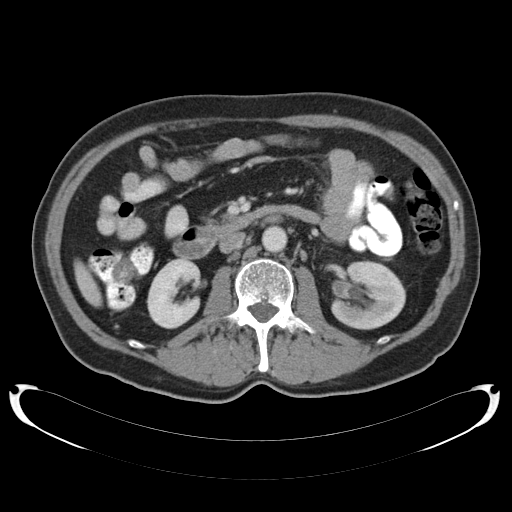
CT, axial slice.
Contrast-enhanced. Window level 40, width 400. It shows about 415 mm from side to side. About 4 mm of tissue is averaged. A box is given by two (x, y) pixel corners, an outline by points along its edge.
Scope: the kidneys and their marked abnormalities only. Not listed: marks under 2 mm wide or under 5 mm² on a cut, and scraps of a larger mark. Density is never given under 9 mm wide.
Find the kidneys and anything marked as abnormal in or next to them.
Right kidney tissue: (146, 257)-(202, 331). Left kidney tissue: outline (365, 260) (385, 265) (397, 276) (398, 279) (401, 281) (402, 285) (405, 287) (406, 302) (401, 312) (391, 322) (378, 328) (362, 330) (359, 328) (350, 327) (347, 324) (339, 321) (333, 315) (332, 303) (336, 300) (341, 300) (346, 303) (349, 303) (351, 306) (357, 306) (360, 308) (365, 308) (373, 304) (374, 301) (369, 296) (369, 292) (366, 289) (366, 287) (362, 283) (358, 283) (357, 281) (353, 281) (350, 279) (347, 270) (350, 264) (354, 262) (364, 262), at the level of its mid portion.
Lesion in the left renal pelvis, 14 x 11 mm, at (334, 279)-(348, 296); about 40 HU inside, lower than the kidney tissue beside it (about 75 HU).
No focal abnormality is marked in the right kidney on this image.